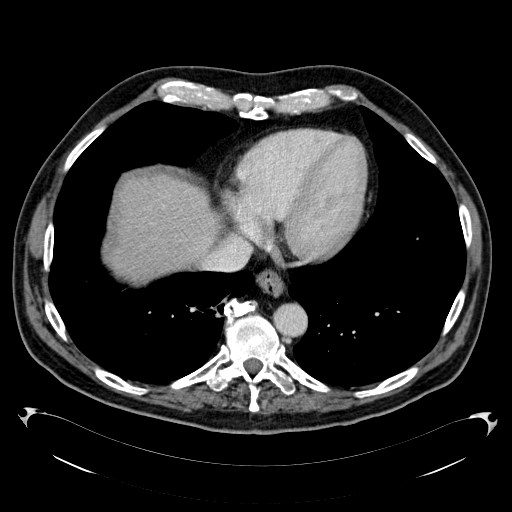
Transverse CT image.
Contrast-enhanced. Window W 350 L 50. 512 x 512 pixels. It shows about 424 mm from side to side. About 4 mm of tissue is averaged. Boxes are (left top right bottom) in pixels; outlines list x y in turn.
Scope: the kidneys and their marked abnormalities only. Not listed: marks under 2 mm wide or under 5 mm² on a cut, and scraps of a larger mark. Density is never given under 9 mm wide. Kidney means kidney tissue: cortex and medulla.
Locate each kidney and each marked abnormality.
This slice is about 7 cm above the level of the kidney and shows no kidney.